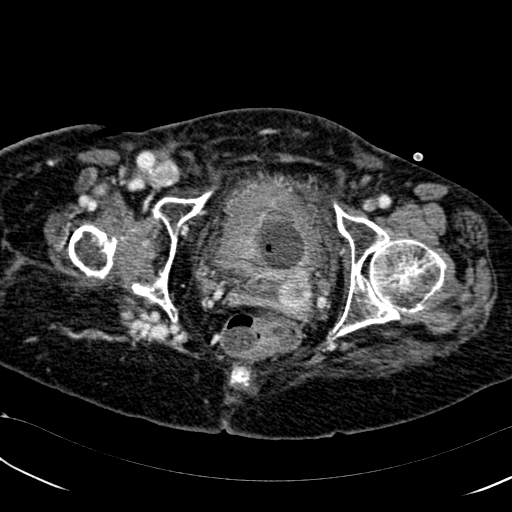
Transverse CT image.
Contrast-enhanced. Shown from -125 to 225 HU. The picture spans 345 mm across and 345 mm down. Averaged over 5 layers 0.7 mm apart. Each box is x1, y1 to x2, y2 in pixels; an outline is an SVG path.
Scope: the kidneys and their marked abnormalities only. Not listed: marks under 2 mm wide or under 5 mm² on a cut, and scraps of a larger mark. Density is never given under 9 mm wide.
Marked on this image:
This slice is roughly 18 cm below the level of the kidney and shows no kidney.